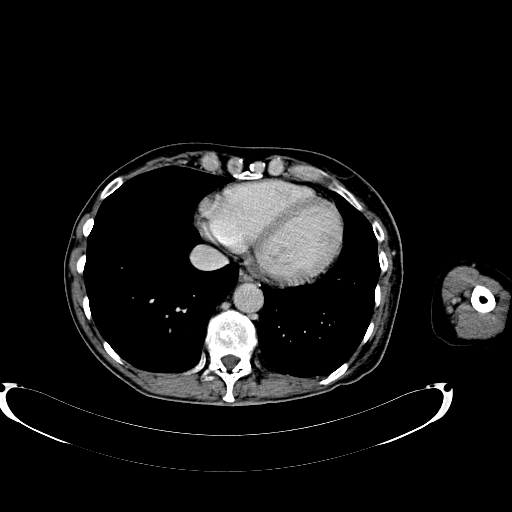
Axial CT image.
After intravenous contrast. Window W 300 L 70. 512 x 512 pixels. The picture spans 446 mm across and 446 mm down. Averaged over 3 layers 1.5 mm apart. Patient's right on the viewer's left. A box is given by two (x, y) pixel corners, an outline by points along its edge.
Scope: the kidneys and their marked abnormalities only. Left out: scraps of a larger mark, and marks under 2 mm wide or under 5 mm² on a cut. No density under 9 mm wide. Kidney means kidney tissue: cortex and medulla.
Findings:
This slice is about 7 cm above the level of the kidneys and shows no kidney.